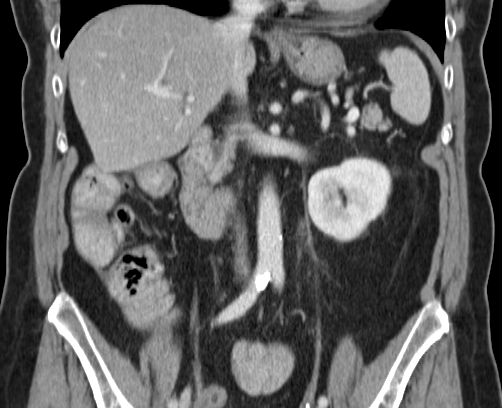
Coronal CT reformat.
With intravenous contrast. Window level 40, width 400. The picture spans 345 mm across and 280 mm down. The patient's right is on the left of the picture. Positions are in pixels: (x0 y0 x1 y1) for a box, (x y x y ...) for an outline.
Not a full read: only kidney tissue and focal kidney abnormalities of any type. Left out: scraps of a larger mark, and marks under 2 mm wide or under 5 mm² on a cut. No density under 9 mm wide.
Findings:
The right kidney is not seen on this cut. The left renal parenchyma is at (306 155 393 243).
No focal abnormality is recorded in the left kidney on this cut.